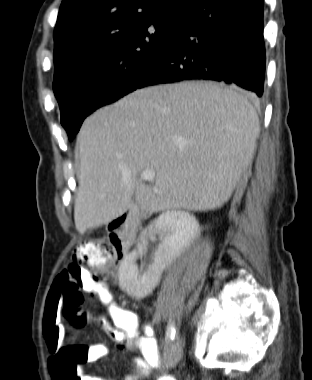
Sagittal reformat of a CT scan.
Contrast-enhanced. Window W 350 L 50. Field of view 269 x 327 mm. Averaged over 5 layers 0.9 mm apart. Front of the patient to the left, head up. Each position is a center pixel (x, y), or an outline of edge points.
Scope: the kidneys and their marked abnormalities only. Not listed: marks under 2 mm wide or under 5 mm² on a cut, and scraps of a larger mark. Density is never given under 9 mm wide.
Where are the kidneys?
Right kidney tissue: outline (166, 211) (191, 212) (196, 216) (199, 223) (200, 233) (195, 240) (184, 251) (180, 253) (166, 269) (158, 285) (146, 297) (139, 299) (129, 294) (122, 289) (118, 284) (119, 265) (123, 258) (134, 248) (136, 244) (145, 241) (138, 252) (139, 259) (136, 266) (138, 270) (141, 273) (148, 265) (152, 263) (152, 258) (159, 247) (159, 242) (161, 238) (158, 230) (152, 222).
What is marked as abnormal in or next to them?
None to list on this cut.